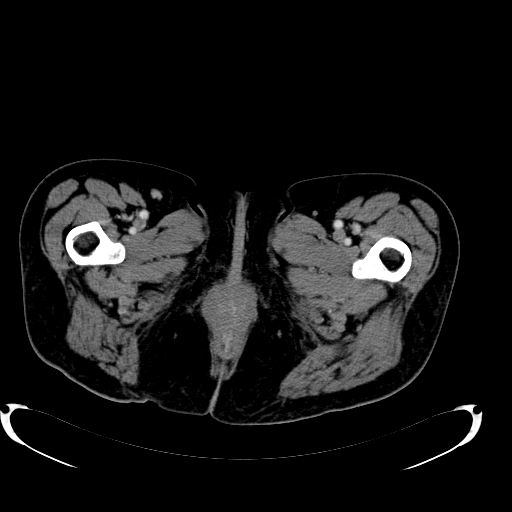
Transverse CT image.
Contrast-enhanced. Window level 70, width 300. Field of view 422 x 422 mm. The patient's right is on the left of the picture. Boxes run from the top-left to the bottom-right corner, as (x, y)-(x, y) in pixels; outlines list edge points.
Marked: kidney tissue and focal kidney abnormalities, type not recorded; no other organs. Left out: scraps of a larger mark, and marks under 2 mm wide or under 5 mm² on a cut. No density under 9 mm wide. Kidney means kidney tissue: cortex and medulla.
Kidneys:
No kidney is on this slice, which lies about 25 cm below the level of the kidneys.